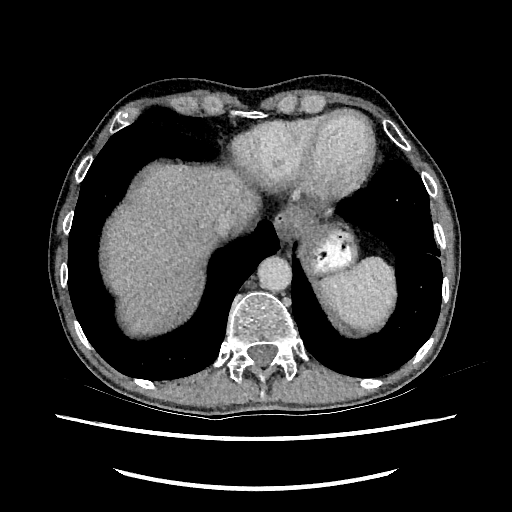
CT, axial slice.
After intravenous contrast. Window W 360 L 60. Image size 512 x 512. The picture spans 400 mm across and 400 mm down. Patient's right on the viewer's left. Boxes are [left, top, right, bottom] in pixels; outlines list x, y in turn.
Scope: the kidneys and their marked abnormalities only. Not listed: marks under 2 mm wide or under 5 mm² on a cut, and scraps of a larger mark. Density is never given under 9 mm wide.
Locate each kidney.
No kidney is on this slice, which lies less than 3 cm above the level of the kidneys.
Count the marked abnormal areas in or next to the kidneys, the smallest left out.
None.